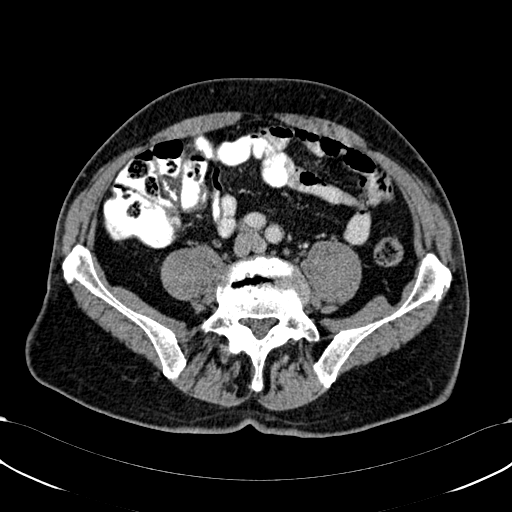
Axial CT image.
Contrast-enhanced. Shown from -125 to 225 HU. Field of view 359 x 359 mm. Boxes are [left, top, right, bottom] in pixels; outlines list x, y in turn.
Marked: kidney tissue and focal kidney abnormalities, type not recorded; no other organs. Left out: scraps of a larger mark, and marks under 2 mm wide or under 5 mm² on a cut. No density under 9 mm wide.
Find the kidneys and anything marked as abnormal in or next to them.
No kidney is on this slice, which lies about 3 cm below the level of the kidneys.